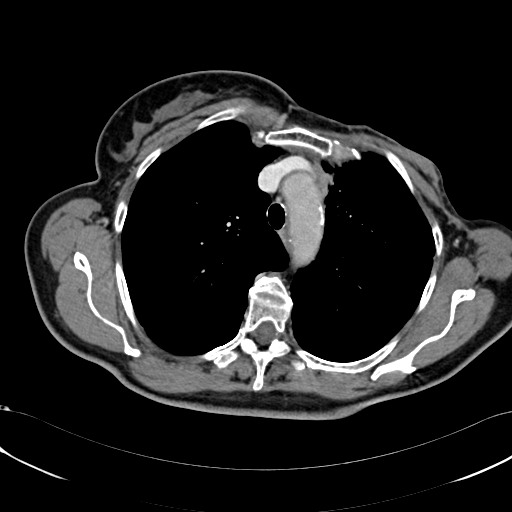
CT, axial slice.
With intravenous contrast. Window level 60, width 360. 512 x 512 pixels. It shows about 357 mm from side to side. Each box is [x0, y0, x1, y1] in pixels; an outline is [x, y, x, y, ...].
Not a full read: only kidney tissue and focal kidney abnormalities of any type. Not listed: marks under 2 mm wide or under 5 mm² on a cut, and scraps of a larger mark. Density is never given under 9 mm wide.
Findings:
No kidney is on this slice, which lies about 22 cm above the level of the kidneys.